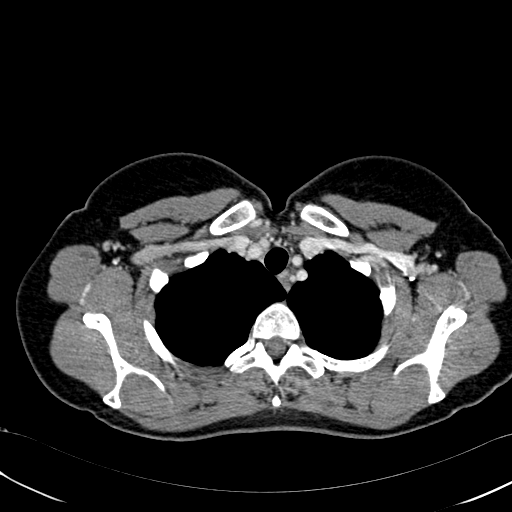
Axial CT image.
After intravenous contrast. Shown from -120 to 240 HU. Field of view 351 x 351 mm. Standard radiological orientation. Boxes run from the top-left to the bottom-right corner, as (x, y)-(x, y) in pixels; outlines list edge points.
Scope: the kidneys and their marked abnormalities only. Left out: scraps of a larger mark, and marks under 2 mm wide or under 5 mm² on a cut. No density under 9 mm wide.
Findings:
The slice lies above the level of the kidneys, by roughly 21 cm; no kidney tissue is cut.